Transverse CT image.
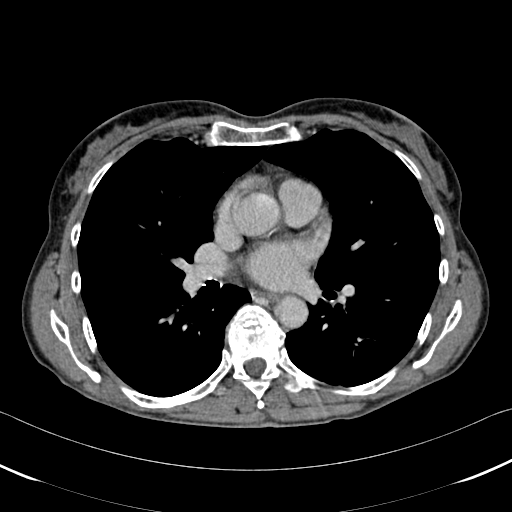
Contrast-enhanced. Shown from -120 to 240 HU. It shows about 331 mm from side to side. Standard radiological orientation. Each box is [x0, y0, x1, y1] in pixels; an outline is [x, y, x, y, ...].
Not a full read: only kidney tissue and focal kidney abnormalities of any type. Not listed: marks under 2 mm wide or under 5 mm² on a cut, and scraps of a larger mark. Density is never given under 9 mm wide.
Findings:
The slice lies above the level of the kidneys, by about 12 cm; no kidney tissue is cut.